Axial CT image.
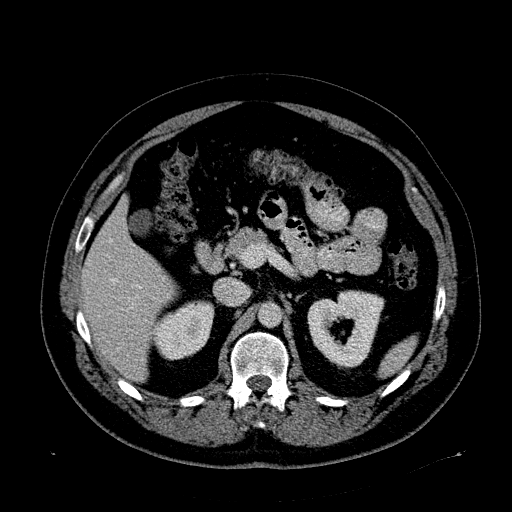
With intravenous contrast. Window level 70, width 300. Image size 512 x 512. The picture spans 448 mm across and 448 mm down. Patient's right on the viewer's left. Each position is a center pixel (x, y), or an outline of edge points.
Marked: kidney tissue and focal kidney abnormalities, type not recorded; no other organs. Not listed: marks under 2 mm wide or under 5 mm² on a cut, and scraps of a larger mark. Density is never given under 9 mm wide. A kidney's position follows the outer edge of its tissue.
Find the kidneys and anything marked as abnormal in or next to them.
Right kidney tissue: outline (192, 303) (195, 305) (198, 303) (213, 305) (213, 326) (211, 327) (207, 342) (199, 350) (187, 354) (183, 358) (166, 358) (164, 355) (161, 354) (158, 345) (158, 323) (162, 319) (164, 319) (168, 314) (173, 314) (182, 307); the slice crosses its upper pole. Left kidney tissue: outline (349, 290) (369, 293) (383, 300) (382, 313) (373, 336) (371, 349) (363, 361) (359, 365) (353, 367) (339, 365) (331, 361) (320, 351) (313, 341) (308, 322) (308, 310) (310, 312) (314, 303) (321, 301) (322, 299) (329, 299) (336, 303) (338, 301) (339, 294) (347, 292).
No focal abnormality is marked in either kidney on this image.